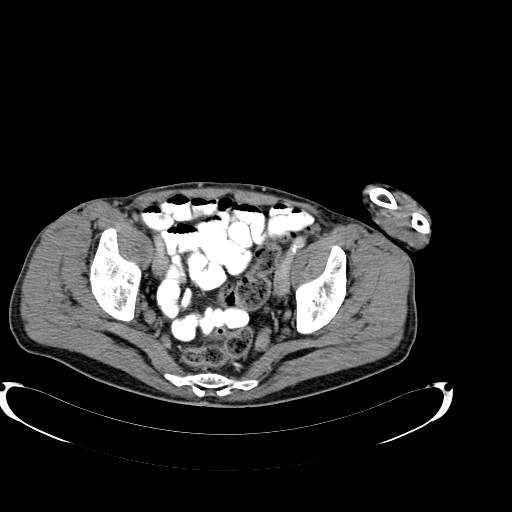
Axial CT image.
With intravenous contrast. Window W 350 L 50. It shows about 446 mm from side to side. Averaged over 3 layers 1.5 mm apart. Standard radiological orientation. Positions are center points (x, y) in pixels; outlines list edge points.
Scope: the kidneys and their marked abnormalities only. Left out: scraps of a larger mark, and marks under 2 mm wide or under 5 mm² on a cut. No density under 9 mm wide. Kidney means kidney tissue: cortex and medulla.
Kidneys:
This slice is about 12 cm below the level of the kidneys and shows no kidney.